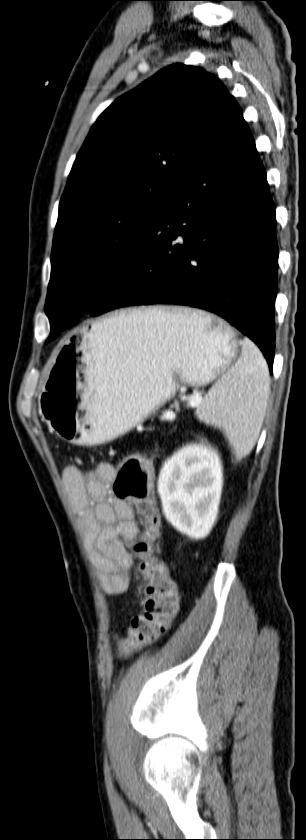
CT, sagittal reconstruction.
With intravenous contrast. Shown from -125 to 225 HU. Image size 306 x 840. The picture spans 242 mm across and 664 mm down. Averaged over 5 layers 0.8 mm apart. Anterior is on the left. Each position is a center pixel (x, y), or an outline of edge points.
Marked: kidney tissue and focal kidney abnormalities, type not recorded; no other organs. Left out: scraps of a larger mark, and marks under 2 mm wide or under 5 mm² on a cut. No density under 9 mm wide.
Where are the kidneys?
Left kidney tissue: outline (196, 442) (204, 442) (215, 448) (218, 452) (224, 469) (224, 485) (219, 507) (219, 515) (209, 535) (204, 539) (191, 540) (172, 527) (166, 519) (163, 513) (161, 500) (157, 492) (157, 479) (163, 463) (173, 452) (186, 444).
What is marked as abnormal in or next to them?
- Abnormality of the left kidney, at center (188, 463); seen only at its margin on this cut.